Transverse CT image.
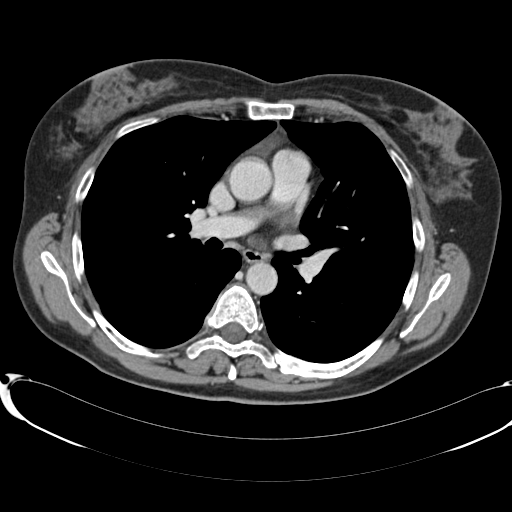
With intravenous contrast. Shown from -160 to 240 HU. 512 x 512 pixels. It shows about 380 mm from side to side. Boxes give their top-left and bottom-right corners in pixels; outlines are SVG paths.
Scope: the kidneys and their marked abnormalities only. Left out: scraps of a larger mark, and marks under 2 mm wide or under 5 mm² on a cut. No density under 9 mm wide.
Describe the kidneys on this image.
This slice is roughly 17 cm above the level of the kidneys and shows no kidney.